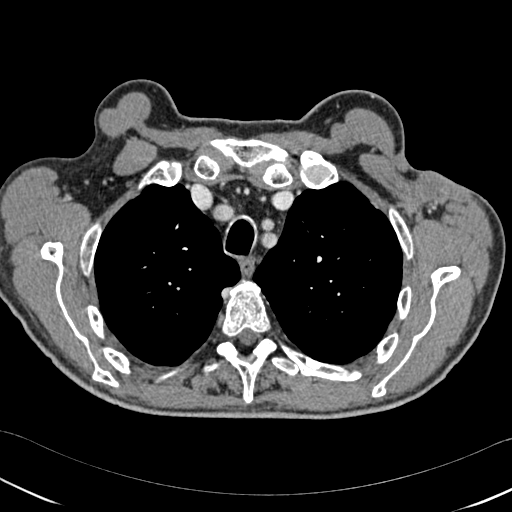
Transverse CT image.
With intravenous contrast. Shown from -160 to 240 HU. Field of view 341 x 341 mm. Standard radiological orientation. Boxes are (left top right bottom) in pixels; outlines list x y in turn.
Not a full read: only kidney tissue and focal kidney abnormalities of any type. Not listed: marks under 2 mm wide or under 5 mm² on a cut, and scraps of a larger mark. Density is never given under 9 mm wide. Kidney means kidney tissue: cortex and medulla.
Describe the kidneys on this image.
This slice is about 20 cm above the level of the kidneys and shows no kidney.